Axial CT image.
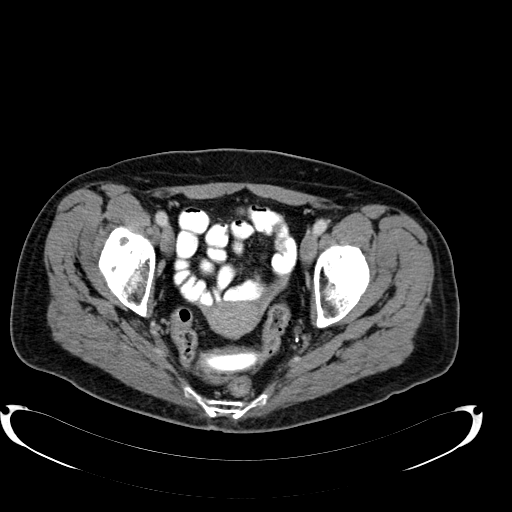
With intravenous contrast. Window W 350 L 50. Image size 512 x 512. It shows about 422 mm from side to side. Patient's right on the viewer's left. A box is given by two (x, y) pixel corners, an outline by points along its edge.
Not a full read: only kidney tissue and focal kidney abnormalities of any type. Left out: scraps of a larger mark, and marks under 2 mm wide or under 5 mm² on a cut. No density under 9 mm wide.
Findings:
The slice lies below the level of the kidneys, by about 15 cm; no kidney tissue is cut.